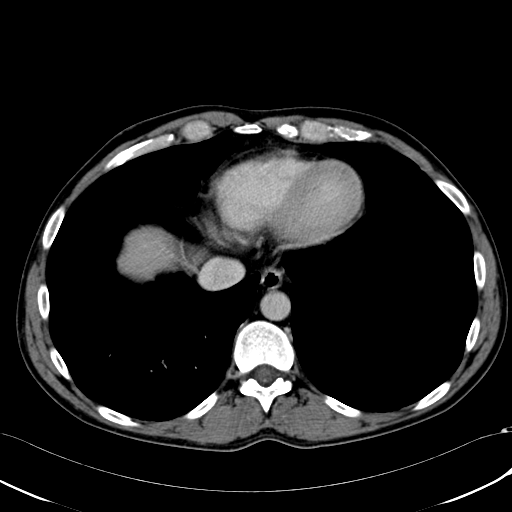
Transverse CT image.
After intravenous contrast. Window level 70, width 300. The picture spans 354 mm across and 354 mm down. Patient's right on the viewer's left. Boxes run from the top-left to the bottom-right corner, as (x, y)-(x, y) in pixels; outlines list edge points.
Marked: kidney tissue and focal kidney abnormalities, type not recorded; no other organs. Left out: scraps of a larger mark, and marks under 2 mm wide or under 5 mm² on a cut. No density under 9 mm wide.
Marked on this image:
This slice is roughly 6 cm above the level of the kidneys and shows no kidney.